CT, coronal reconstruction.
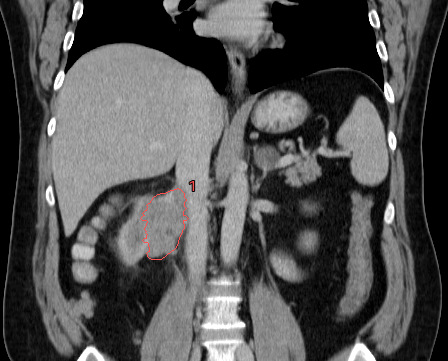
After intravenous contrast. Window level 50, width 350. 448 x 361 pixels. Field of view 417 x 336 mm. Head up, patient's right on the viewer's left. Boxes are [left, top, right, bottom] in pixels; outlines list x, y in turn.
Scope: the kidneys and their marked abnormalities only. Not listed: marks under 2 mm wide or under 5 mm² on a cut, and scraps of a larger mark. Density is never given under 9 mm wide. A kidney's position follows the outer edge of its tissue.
Right kidney tissue: in two parts, outline [142, 196, 155, 197, 152, 204, 148, 206, 149, 211, 144, 214, 146, 216, 142, 218, 149, 220, 146, 229, 148, 230, 147, 232, 149, 234, 148, 240, 144, 241, 150, 242, 151, 252, 148, 254, 149, 256, 145, 256, 138, 263, 133, 266, 129, 266, 123, 261, 119, 254, 117, 239, 127, 219, 131, 214, 136, 202] and [180, 200, 191, 219]. Left kidney tissue: outline [309, 234, 313, 234, 315, 237, 315, 245, 313, 248, 307, 248, 303, 245, 303, 238, 305, 235].
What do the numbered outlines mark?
1. Focal lesion of the right kidney, medial part, 68 x 39 mm, average density 65 HU, close to the kidney tissue beside it (about 65 HU).